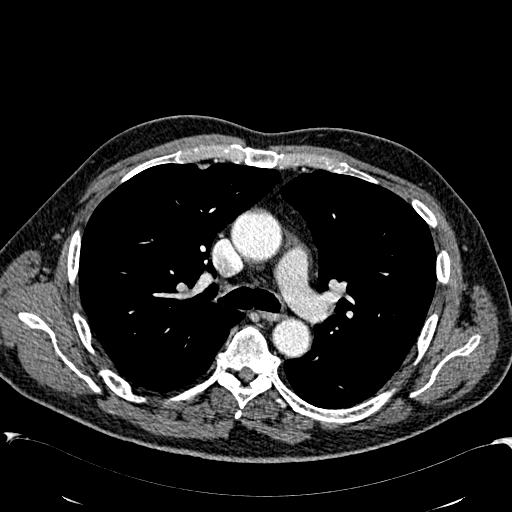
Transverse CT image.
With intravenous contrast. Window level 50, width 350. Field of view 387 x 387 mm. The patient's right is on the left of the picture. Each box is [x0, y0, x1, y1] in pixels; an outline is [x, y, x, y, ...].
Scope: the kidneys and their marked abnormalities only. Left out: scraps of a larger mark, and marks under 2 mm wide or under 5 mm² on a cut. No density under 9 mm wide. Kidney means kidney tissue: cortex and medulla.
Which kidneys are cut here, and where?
No kidney is on this slice, which lies roughly 15 cm above the level of the kidneys.
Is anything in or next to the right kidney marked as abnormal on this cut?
No.
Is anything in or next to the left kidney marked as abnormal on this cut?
No.